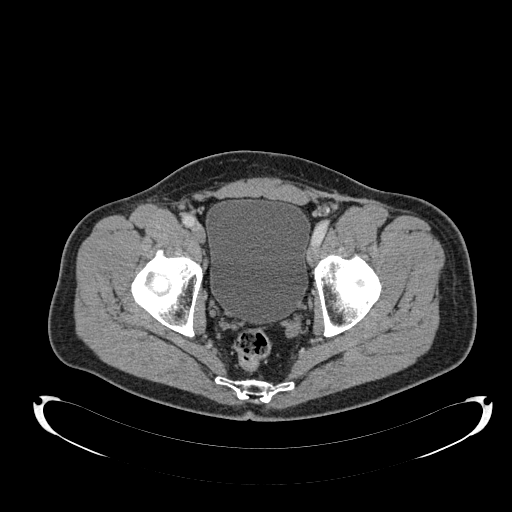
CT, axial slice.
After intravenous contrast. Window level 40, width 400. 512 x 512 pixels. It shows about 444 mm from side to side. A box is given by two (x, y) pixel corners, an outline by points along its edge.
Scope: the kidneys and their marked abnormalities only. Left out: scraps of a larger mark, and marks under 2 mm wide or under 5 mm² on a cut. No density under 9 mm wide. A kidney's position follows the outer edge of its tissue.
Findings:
The slice lies below the level of the kidneys, by roughly 15 cm; no kidney tissue is cut.